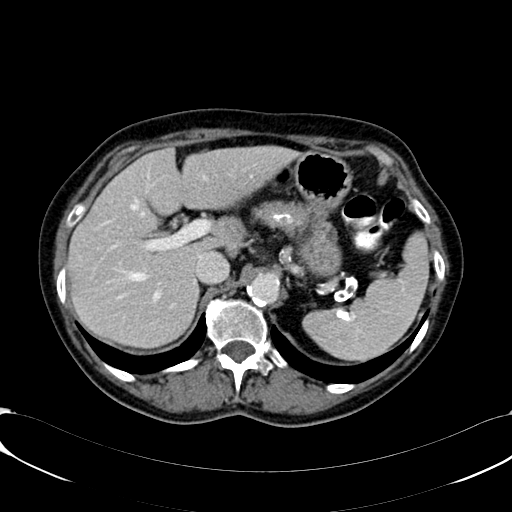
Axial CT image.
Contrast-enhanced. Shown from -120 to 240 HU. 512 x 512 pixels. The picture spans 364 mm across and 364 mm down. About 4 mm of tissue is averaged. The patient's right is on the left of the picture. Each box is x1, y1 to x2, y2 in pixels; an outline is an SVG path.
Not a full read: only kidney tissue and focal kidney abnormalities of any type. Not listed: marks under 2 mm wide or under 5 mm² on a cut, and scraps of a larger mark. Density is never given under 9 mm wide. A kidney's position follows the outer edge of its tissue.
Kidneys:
This slice is less than 3 cm above the level of the kidneys and shows no kidney.